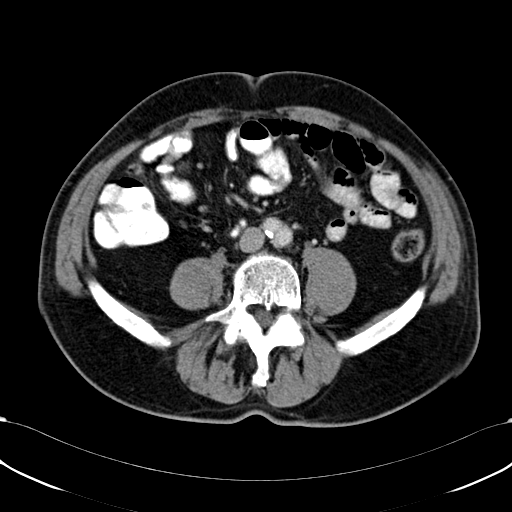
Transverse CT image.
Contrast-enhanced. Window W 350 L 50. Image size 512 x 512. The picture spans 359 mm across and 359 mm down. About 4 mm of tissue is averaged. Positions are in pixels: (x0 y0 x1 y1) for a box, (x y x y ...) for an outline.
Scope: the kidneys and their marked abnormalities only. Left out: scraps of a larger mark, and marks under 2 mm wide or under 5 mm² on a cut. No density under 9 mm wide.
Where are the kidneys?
This slice is less than 3 cm below the level of the kidneys and shows no kidney.
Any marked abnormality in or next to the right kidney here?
No.
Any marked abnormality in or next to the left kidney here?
No.